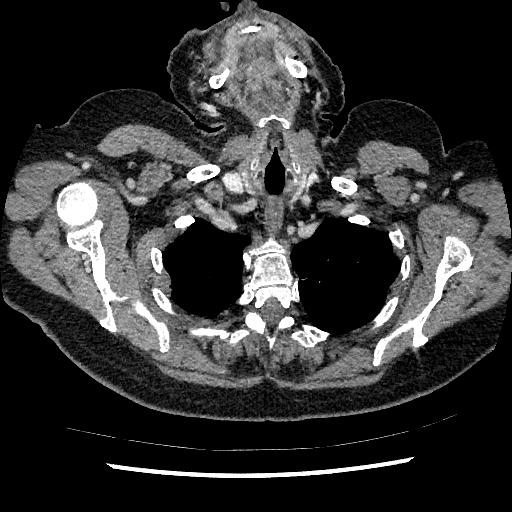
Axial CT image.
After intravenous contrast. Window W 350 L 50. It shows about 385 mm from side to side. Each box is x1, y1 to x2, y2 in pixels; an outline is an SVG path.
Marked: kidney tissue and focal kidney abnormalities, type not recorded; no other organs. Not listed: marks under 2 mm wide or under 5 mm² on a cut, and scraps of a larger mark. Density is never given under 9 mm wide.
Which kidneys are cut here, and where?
The slice lies above the level of the kidneys, by roughly 18 cm; no kidney tissue is cut.
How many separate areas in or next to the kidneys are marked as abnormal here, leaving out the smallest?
None.